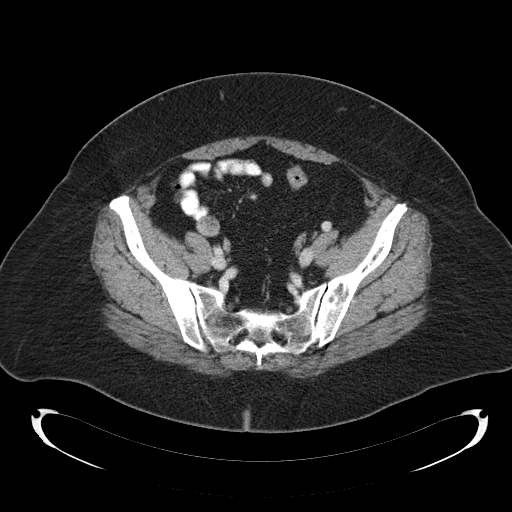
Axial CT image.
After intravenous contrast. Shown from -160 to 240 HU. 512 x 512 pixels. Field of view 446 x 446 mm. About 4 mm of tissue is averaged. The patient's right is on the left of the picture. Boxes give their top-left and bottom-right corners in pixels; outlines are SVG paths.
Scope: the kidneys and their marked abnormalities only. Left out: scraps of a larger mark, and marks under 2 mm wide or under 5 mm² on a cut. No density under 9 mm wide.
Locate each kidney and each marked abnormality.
The slice lies below the level of the kidneys, by roughly 8 cm; no kidney tissue is cut.